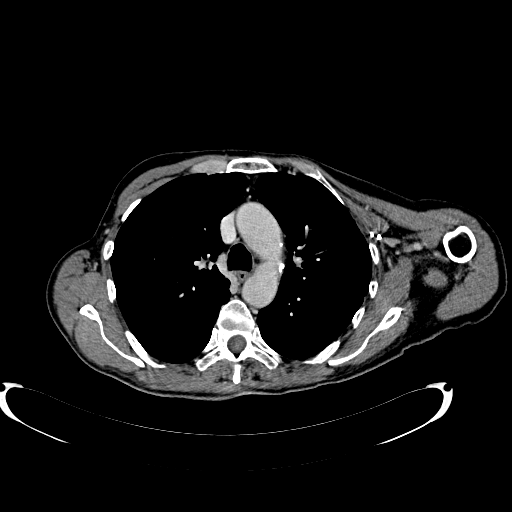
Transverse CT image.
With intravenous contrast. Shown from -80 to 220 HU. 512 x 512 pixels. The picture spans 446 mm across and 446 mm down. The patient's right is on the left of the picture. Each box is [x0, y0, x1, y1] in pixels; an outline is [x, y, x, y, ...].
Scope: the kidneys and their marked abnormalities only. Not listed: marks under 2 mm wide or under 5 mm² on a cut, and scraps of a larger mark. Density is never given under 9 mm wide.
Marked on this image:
The slice lies above the level of the kidneys, by roughly 20 cm; no kidney tissue is cut.